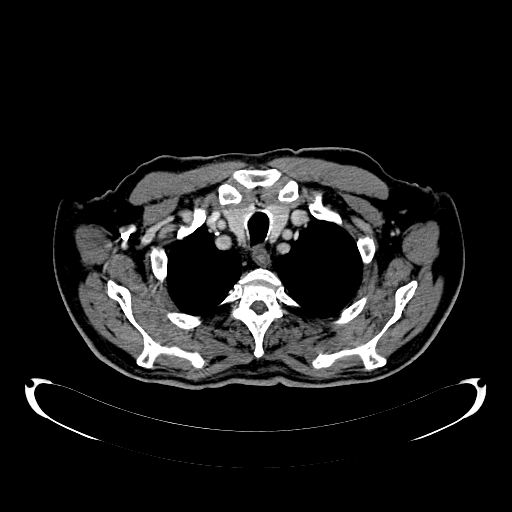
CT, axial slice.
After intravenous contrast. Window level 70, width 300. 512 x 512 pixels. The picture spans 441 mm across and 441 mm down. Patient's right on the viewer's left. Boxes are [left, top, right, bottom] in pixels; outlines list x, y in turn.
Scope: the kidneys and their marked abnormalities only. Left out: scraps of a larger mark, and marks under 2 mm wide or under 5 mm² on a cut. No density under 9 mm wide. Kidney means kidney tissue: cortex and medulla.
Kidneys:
The slice lies above the level of the kidneys, by about 24 cm; no kidney tissue is cut.